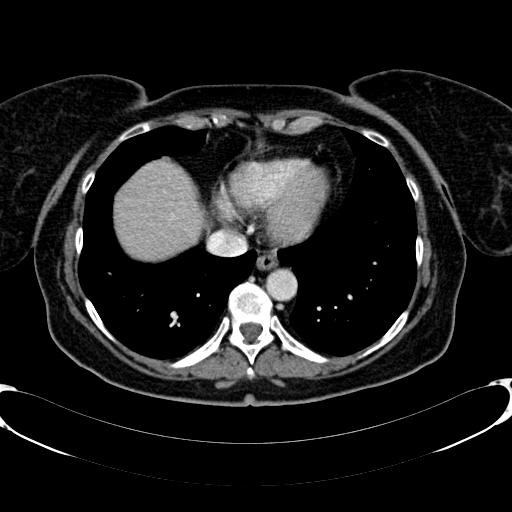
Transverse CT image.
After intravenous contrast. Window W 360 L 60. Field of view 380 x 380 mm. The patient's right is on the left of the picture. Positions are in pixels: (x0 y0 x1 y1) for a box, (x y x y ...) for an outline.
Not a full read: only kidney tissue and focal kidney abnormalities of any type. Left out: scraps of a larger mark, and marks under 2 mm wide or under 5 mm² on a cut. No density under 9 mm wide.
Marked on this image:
The slice lies above the level of the kidney, by about 8 cm; no kidney tissue is cut.